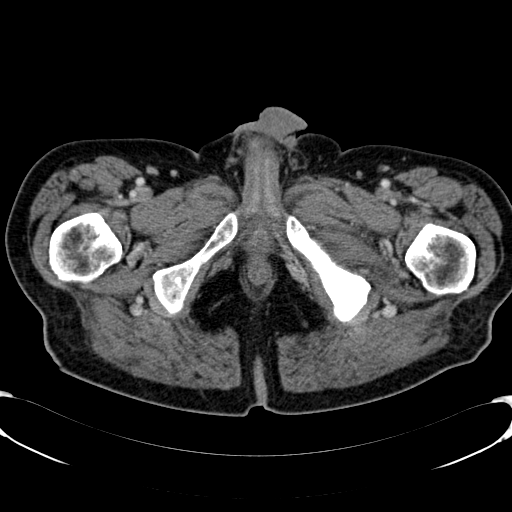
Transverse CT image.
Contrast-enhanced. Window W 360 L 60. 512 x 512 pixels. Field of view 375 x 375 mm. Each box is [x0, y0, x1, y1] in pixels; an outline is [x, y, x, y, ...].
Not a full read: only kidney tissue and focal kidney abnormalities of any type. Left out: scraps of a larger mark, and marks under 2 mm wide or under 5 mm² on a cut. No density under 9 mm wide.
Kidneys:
The slice lies below the level of the kidneys, by roughly 22 cm; no kidney tissue is cut.